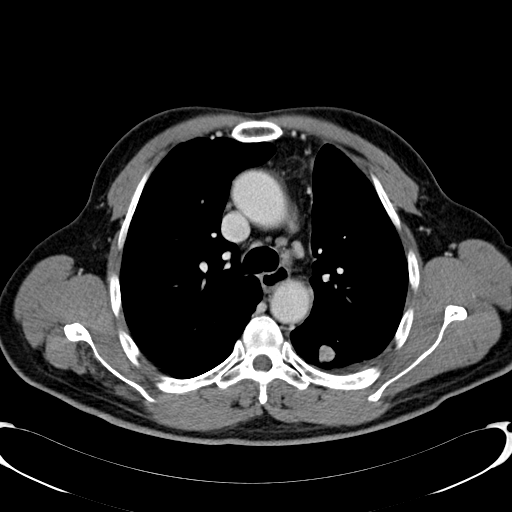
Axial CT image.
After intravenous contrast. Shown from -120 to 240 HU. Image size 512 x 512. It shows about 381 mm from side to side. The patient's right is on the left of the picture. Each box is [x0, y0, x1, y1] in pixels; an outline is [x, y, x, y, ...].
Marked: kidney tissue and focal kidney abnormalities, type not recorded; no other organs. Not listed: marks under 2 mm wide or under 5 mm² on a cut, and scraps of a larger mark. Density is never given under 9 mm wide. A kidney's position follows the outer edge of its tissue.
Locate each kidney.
No kidney is on this slice, which lies roughly 19 cm above the level of the kidneys.
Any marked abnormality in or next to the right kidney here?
No.
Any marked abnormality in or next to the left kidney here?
No.